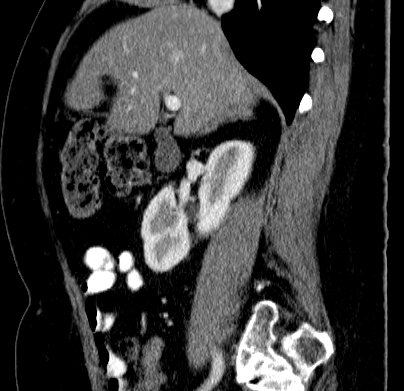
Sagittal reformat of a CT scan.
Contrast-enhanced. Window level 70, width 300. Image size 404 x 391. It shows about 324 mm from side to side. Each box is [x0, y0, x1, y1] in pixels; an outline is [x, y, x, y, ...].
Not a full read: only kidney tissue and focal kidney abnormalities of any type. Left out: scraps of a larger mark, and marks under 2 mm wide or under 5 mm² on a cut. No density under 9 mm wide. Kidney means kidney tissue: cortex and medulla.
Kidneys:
Right kidney tissue: in two parts, outline [166, 185, 169, 185, 172, 188, 177, 205, 177, 210, 183, 214, 184, 221, 187, 224, 187, 229, 189, 231, 187, 240, 190, 243, 186, 255, 181, 260, 171, 268, 159, 272, 152, 269, 146, 260, 144, 252, 144, 237, 141, 227, 143, 224, 146, 210, 149, 208, 150, 204] and outline [233, 139, 243, 140, 251, 145, 249, 172, 243, 182, 241, 190, 229, 205, 227, 211, 220, 220, 217, 228, 212, 231, 202, 231, 199, 228, 202, 217, 202, 202, 199, 190, 205, 181, 206, 162, 216, 147, 220, 144].
The right kidney shows no marked focal lesion here.